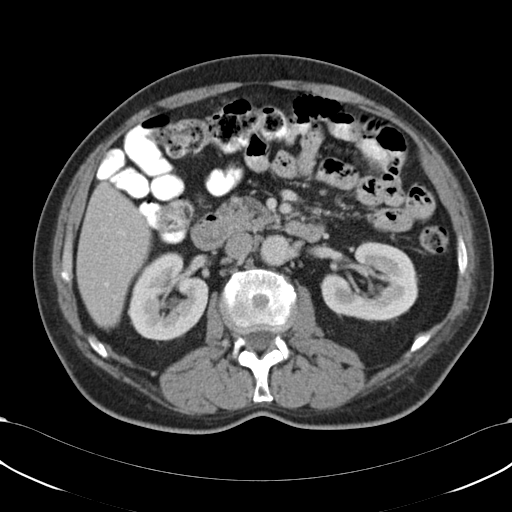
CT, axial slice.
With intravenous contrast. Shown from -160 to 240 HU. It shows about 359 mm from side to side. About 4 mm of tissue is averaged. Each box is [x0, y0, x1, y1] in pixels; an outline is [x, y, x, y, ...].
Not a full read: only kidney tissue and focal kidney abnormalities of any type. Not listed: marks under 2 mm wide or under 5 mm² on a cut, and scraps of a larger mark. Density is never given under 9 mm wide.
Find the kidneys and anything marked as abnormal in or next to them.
The right renal parenchyma is at [128, 252, 210, 341]. Left kidney [320, 240, 420, 323].
No focal abnormality is recorded in either kidney on this cut.